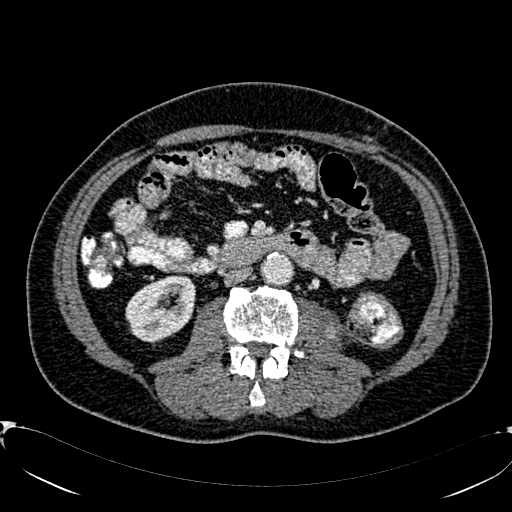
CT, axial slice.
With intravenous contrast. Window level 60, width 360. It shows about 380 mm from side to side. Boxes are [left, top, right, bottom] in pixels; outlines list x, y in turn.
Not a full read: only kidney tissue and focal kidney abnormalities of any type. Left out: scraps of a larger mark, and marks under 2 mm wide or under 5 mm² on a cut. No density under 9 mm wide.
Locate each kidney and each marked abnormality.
The right renal parenchyma is at [124, 275, 197, 343], at the level of its lower third. The left renal fossa holds no kidney.
The right kidney shows no marked lesion here.